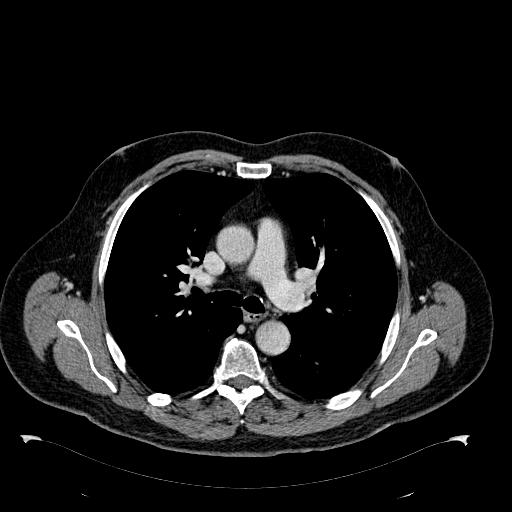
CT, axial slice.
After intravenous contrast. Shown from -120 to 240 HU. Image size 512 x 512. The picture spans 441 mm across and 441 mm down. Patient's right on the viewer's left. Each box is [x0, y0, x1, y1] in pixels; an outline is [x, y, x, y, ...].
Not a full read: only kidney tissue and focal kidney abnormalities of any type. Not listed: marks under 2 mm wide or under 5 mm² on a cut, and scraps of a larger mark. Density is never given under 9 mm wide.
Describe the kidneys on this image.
The slice lies above the level of the kidneys, by roughly 14 cm; no kidney tissue is cut.